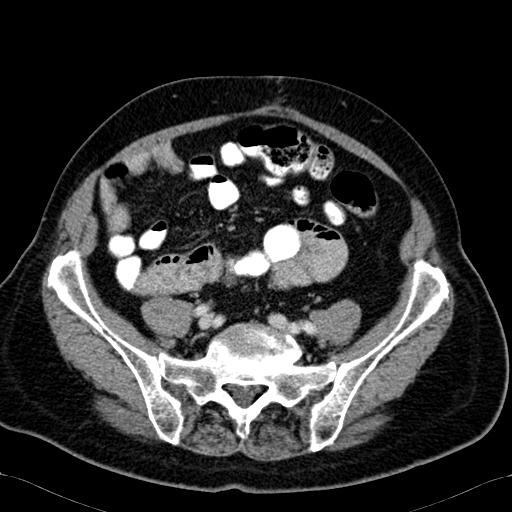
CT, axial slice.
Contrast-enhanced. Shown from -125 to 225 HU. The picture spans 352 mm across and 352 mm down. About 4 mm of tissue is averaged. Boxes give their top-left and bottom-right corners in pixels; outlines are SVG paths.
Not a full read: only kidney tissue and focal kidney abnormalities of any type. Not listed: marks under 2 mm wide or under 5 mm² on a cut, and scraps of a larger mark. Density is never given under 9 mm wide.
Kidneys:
This slice is roughly 6 cm below the level of the kidney and shows no kidney.